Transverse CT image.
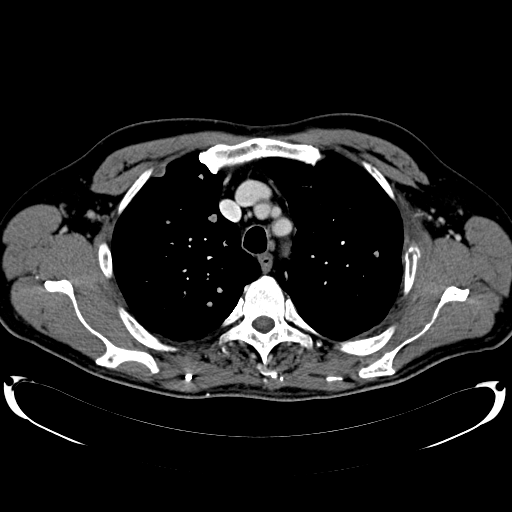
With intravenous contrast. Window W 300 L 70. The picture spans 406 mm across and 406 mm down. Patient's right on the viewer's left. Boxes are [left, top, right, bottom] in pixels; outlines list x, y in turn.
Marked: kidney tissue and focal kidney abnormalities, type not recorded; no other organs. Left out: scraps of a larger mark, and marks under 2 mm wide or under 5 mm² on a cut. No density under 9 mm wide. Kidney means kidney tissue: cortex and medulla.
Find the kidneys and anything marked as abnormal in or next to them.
The slice lies above the level of the kidneys, by roughly 23 cm; no kidney tissue is cut.